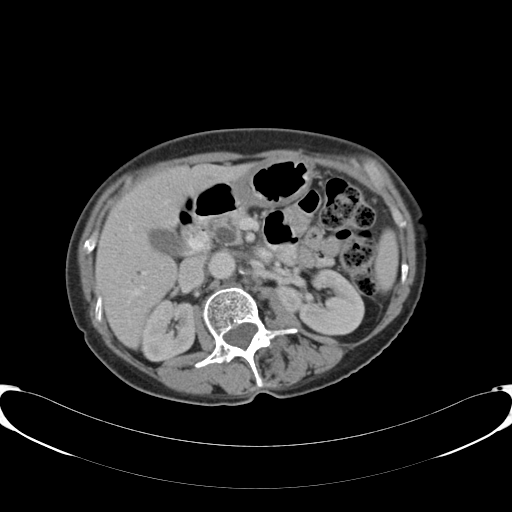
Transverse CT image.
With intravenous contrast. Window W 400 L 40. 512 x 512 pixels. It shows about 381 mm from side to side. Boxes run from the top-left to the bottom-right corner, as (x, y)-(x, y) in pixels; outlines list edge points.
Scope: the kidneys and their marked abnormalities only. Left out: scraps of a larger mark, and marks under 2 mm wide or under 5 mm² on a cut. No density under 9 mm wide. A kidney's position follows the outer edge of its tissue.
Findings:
The right renal parenchyma is at (140, 298)-(197, 364). The left renal parenchyma is at (274, 268)-(367, 337), cut through its mid portion.
No focal abnormality is marked in either kidney on this image.